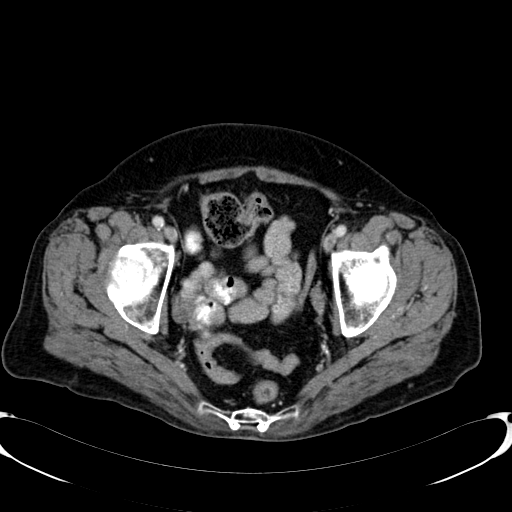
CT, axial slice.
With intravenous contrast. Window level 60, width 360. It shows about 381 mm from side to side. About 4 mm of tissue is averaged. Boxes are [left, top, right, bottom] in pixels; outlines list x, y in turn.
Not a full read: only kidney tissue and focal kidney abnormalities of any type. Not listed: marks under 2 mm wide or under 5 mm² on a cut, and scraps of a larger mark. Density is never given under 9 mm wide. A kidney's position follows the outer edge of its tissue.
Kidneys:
No kidney is on this slice, which lies roughly 11 cm below the level of the kidney.